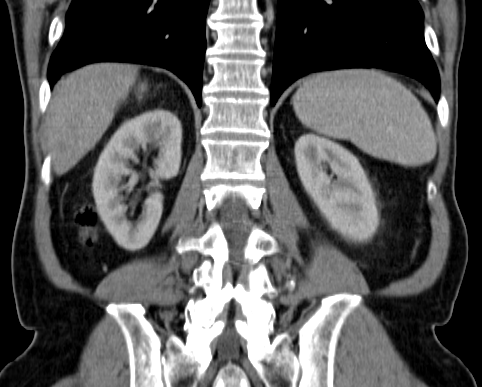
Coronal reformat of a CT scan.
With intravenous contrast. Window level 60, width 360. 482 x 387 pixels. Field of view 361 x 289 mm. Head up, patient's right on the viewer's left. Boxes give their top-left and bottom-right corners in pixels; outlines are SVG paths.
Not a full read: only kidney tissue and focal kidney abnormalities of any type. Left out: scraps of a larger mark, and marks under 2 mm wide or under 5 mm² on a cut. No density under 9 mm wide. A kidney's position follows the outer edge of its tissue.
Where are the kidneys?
The right renal parenchyma is at x1=90 y1=107 x2=185 y2=253. The left renal parenchyma is at x1=292 y1=130 x2=380 y2=242.
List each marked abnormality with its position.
No abnormality is recorded in either kidney on this cut.